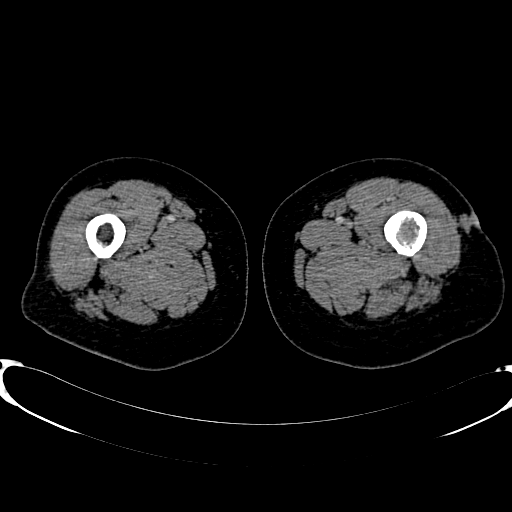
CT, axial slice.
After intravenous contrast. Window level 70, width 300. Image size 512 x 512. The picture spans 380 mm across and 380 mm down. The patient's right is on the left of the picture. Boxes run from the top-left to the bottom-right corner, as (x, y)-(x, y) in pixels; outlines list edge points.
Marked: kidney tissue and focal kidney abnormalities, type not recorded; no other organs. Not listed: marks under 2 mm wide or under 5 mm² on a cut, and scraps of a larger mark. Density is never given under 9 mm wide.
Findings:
This slice is about 28 cm below the level of the kidneys and shows no kidney.